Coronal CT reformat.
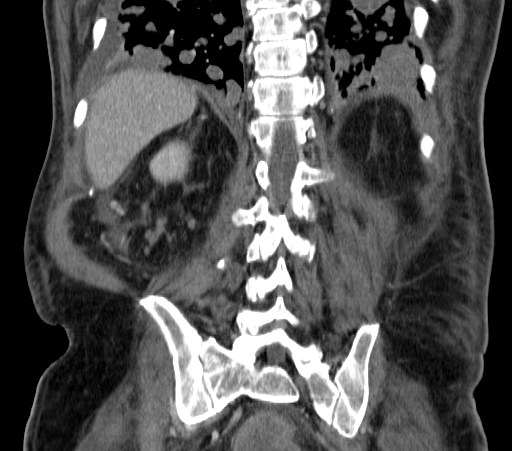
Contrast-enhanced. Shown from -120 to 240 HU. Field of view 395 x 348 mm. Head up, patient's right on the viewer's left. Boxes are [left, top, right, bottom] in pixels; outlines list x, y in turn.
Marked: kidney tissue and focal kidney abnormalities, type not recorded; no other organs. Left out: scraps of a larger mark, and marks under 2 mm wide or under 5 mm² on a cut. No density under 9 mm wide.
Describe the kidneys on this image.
Right kidney [149, 142, 190, 185]. No left kidney on this image.
Right renal focal abnormality, at [144, 227, 166, 238]; only its edge is cut here.